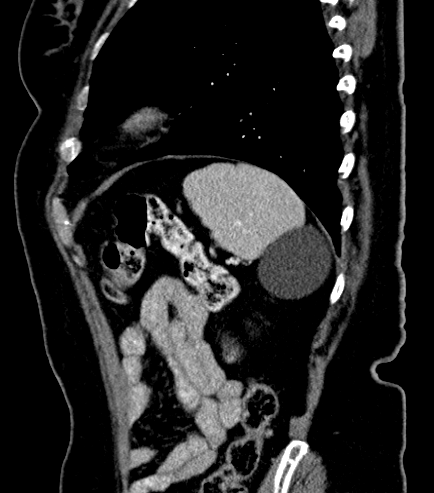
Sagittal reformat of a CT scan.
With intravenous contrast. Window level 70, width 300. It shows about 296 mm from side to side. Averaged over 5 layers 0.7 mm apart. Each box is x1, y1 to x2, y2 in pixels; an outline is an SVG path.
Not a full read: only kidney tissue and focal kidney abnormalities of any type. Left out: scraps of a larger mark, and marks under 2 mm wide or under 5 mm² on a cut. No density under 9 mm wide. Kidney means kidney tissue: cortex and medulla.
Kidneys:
No left kidney tissue is outlined on this cut, only the abnormality.
[{"finding": "abnormality", "kidney": "left", "size": "54 x 44 mm", "density": "mean about 5 HU, near water density", "location": "outline M304 226L313 227L326 242L332 256V268L328 276L309 295L293 299L280 298L269 293L258 279V266L268 249L280 237L296 228Z"}]